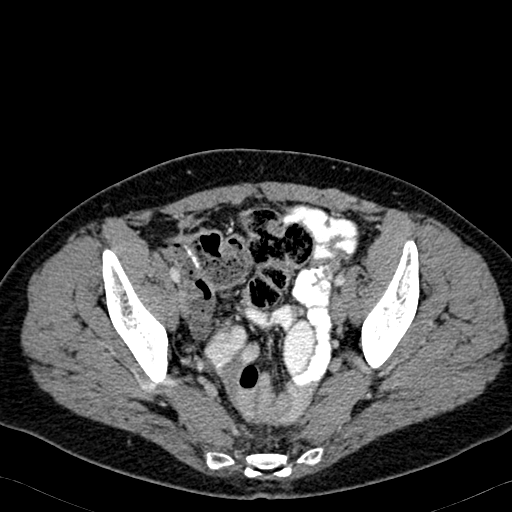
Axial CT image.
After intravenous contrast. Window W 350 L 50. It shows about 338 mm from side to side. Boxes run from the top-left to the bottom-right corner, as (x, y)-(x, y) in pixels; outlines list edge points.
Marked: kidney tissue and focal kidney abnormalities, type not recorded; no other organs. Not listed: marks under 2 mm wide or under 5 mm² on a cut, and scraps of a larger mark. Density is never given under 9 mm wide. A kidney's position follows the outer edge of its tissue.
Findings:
This slice is roughly 11 cm below the level of the kidneys and shows no kidney.